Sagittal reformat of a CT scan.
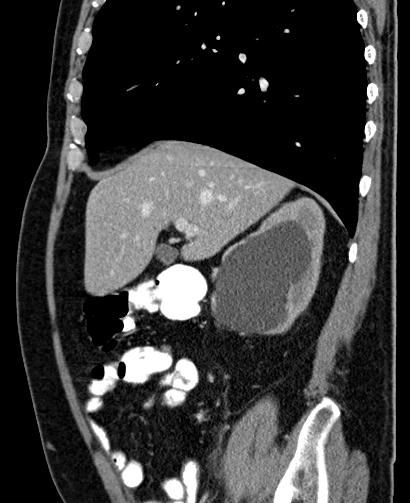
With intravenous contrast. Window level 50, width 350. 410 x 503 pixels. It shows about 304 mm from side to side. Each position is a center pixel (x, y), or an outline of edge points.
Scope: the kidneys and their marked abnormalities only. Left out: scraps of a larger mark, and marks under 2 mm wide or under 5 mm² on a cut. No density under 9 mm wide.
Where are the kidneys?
Right kidney tissue: outline (301, 198) (309, 198) (313, 200) (321, 208) (322, 213) (325, 217) (325, 236) (322, 251) (322, 267) (321, 272) (317, 277) (315, 291) (306, 309) (294, 321) (287, 331) (281, 334) (274, 334) (287, 318) (286, 302) (289, 289) (292, 283) (309, 266) (311, 262) (311, 256) (310, 249) (306, 244) (305, 236) (301, 227) (298, 224) (294, 222) (286, 222) (277, 225) (265, 232) (261, 231) (261, 226) (265, 220) (278, 208) (293, 200).
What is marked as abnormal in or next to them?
The right kidney shows no marked abnormality here.